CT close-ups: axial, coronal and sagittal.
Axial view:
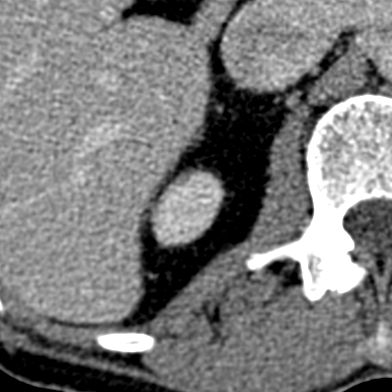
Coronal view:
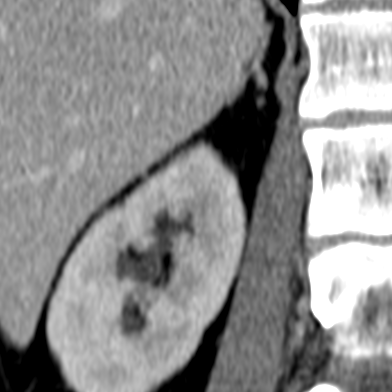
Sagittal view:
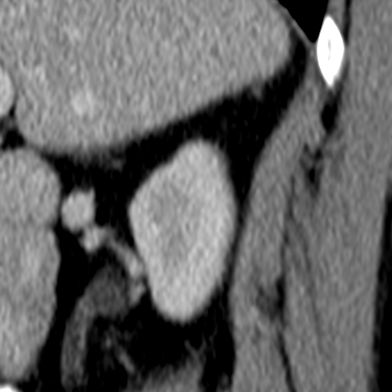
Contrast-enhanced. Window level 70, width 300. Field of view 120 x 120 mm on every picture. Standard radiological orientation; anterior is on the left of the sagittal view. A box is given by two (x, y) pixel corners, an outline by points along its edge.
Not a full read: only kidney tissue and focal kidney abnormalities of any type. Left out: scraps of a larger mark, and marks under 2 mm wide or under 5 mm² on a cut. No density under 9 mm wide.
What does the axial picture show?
Right kidney tissue: (149, 168)-(227, 250); the slice crosses its upper third.
No focal abnormality is marked in the right kidney on this image.
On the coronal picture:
Right kidney (42, 144)-(249, 391).
The right kidney shows no marked focal abnormality here.
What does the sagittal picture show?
The right renal parenchyma is at (127, 138)-(238, 324).
No focal abnormality is recorded in the right kidney on this cut.